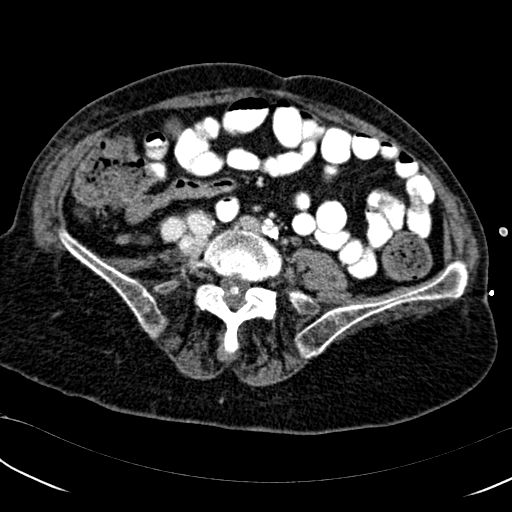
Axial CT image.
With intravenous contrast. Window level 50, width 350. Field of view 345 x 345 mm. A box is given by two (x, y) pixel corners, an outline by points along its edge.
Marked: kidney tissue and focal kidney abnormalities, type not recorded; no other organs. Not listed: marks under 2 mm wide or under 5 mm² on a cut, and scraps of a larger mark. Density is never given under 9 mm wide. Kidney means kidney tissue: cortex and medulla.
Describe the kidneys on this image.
The slice lies below the level of the kidney, by about 5 cm; no kidney tissue is cut.